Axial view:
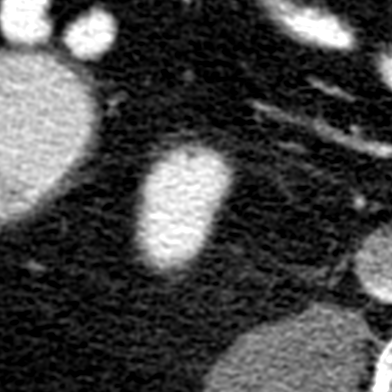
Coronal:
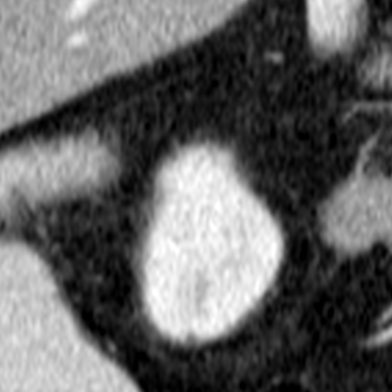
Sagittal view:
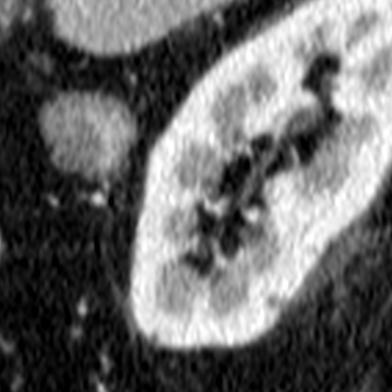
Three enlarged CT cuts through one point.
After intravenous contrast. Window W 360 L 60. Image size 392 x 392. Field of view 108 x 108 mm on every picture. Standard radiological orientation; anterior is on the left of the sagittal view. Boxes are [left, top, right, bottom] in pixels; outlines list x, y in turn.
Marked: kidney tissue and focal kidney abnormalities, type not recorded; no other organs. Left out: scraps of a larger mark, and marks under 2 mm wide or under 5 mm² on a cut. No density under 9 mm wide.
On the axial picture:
Right kidney tissue: outline [199, 147, 217, 150, 220, 156, 231, 164, 231, 188, 228, 196, 220, 202, 217, 215, 212, 218, 212, 226, 209, 229, 206, 243, 201, 246, 201, 251, 195, 257, 189, 258, 183, 266, 161, 266, 152, 263, 151, 257, 143, 251, 143, 246, 140, 243, 140, 211, 143, 208, 143, 187, 148, 184, 148, 176, 154, 170, 154, 164, 158, 163, 165, 156, 165, 153, 183, 148, 185, 150, 184, 156, 191, 161, 198, 156]; the slice crosses its lower third.
- Focal abnormality of the right kidney, at [182, 145, 200, 163]; under 5 mm on this cut.
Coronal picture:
Right kidney tissue: outline [193, 149, 216, 149, 227, 153, 236, 175, 247, 190, 266, 206, 267, 212, 277, 221, 282, 243, 282, 253, 276, 275, 264, 300, 243, 324, 239, 325, 229, 335, 221, 337, 208, 346, 179, 346, 160, 334, 144, 311, 143, 282, 141, 279, 144, 240, 149, 233, 155, 207, 160, 197, 160, 175, 167, 163, 173, 161, 180, 153].
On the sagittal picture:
Right kidney tissue: outline [305, 0, 391, 0, 391, 167, 386, 174, 381, 193, 375, 198, 368, 213, 355, 226, 350, 227, 341, 236, 334, 238, 329, 243, 300, 295, 287, 305, 279, 304, 271, 297, 266, 300, 265, 305, 267, 307, 279, 307, 281, 310, 277, 322, 265, 334, 249, 346, 234, 346, 226, 351, 217, 351, 212, 348, 206, 351, 163, 351, 154, 345, 154, 341, 159, 337, 154, 332, 149, 335, 140, 333, 130, 306, 130, 277, 139, 234, 139, 217, 143, 198, 147, 191, 147, 178, 152, 153, 172, 125, 172, 120, 178, 111, 185, 105, 187, 98, 194, 93, 200, 81, 242, 43, 250, 41, 257, 32, 263, 31, 282, 19, 291, 10, 297, 9] (cut off by the picture's edge).
- Right renal focal abnormality, at [146, 329, 161, 343]; under 5 mm on this cut.
- Right renal focal abnormality, posterior lower third, at [262, 295, 285, 310].